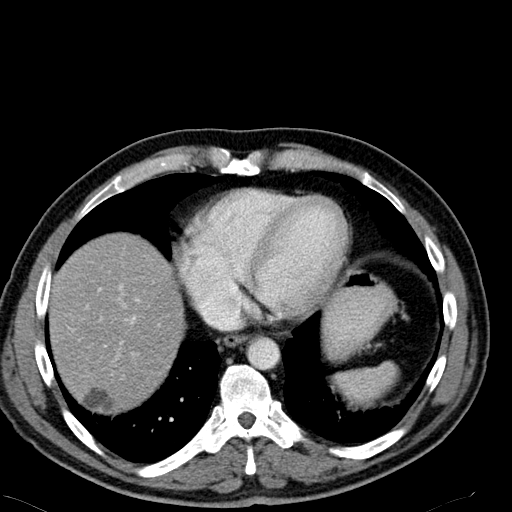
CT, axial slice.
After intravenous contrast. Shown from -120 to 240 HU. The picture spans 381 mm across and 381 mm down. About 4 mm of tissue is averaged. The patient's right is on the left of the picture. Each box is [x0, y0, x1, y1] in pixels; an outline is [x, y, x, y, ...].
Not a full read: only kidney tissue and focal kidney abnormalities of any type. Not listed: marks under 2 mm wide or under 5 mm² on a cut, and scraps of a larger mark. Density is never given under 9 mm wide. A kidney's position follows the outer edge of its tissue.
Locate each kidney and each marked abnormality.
The slice lies above the level of the kidneys, by roughly 8 cm; no kidney tissue is cut.